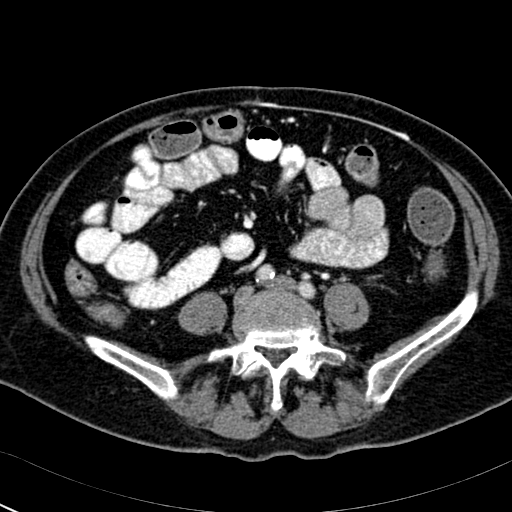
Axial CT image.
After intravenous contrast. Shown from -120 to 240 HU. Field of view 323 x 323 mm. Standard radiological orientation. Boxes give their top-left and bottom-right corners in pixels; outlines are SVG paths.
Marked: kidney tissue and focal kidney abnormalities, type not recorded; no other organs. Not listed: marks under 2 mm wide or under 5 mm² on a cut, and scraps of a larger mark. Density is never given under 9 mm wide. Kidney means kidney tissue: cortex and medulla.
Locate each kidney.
This slice is about 3 cm below the level of the kidneys and shows no kidney.
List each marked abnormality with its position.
None.